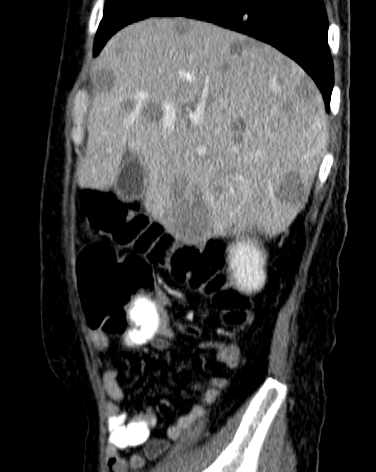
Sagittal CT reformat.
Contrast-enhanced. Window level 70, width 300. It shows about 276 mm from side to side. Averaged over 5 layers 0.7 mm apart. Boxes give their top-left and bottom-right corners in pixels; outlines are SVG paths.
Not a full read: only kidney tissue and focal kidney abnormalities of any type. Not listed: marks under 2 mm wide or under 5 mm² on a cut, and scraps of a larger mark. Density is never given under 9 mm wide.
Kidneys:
The right renal parenchyma is at x1=227 y1=240 x2=268 y2=293.
No abnormality is recorded in the right kidney on this cut.